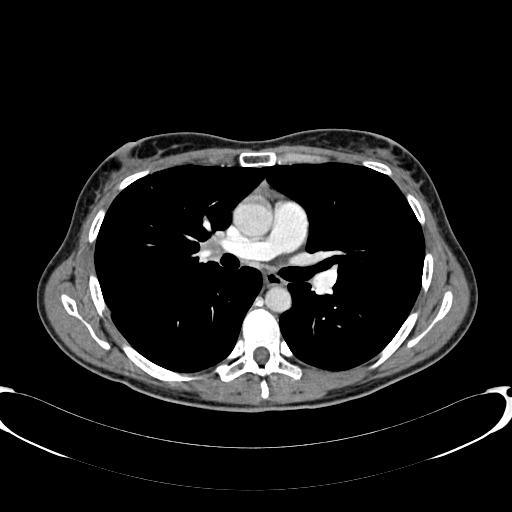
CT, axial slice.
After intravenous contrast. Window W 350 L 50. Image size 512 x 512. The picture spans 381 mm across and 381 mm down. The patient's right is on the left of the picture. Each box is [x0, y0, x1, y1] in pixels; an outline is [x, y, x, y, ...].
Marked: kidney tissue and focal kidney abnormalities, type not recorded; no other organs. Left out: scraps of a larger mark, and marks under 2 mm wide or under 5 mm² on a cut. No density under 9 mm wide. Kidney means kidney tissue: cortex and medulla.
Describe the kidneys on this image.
This slice is about 14 cm above the level of the kidneys and shows no kidney.